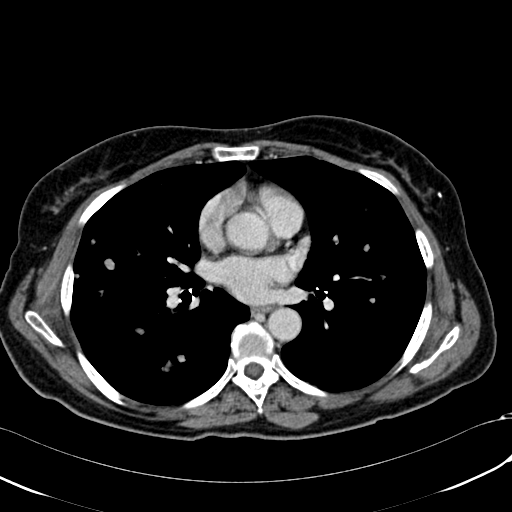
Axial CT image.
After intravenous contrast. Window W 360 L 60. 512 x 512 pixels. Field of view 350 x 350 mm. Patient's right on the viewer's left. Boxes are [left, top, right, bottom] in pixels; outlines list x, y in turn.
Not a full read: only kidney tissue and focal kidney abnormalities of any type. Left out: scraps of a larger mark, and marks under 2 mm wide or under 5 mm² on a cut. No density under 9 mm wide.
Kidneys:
The slice lies above the level of the kidneys, by about 13 cm; no kidney tissue is cut.